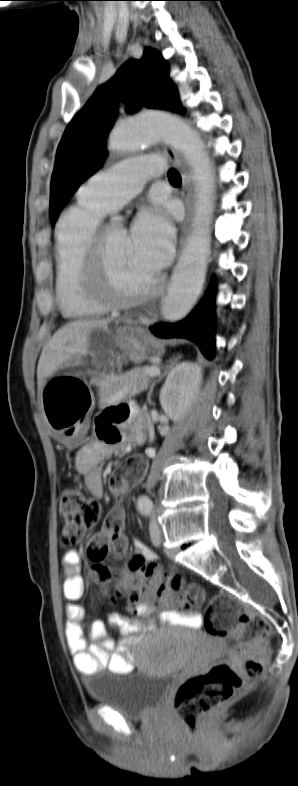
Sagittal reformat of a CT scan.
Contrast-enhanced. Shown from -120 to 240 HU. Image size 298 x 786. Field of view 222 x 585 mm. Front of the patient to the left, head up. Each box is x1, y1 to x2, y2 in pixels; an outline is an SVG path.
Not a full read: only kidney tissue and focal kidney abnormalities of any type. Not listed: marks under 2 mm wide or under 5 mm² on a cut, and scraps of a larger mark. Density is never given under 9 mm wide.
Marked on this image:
Left kidney tissue: outline M183 361H189L201 366V371L203 373V384L194 401L191 403L184 418L181 421H172L160 405V389L170 371L178 363Z.
The left kidney shows no marked lesion here.